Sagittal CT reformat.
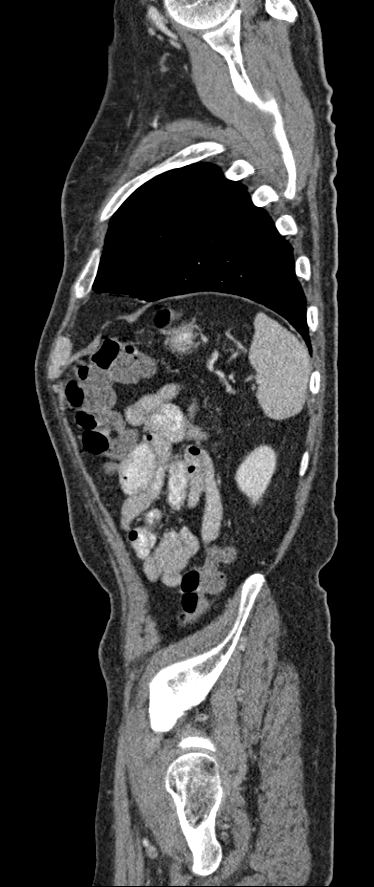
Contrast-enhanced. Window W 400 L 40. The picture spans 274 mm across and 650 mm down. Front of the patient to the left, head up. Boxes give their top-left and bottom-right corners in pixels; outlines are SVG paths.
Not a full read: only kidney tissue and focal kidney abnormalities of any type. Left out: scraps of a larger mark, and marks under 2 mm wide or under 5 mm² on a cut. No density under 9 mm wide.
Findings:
Left kidney tissue: outline M263 447H268L273 451L276 459V470L264 495L258 502H253L239 488L235 474L238 470V466L251 452Z.
No lesion is recorded in the left kidney on this cut.